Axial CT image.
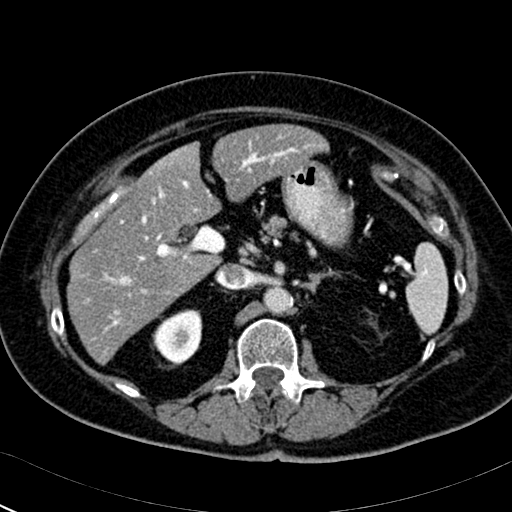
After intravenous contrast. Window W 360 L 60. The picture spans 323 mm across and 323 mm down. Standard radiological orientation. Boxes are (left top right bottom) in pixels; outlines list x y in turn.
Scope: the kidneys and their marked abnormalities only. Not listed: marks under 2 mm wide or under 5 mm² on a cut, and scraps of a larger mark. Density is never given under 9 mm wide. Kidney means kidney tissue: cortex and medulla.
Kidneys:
Right kidney tissue: outline (184 312 193 312 200 317 202 321 201 338 196 350 189 357 181 361 170 360 158 349 156 345 157 333 158 330 171 318); the slice crosses its upper third. The left kidney ends at about this level.
The right kidney shows no marked abnormality here.